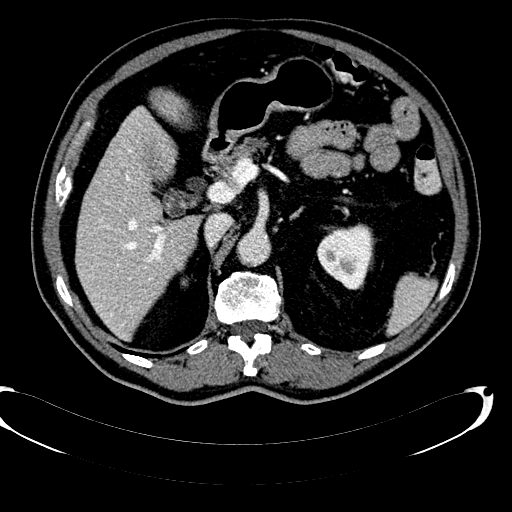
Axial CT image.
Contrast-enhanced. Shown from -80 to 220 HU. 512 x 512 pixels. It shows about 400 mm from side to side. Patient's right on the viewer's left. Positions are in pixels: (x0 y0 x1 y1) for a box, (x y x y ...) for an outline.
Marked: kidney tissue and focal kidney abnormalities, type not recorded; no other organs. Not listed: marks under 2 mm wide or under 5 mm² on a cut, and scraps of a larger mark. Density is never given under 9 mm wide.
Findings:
The right kidney is not seen on this cut. Left kidney tissue: (315 222 374 291), cut through its upper pole.
No focal abnormality is marked in the left kidney on this image.